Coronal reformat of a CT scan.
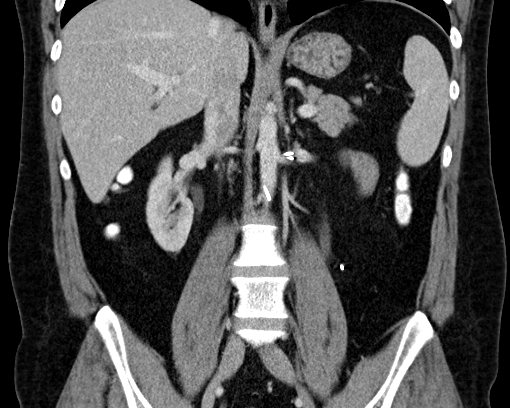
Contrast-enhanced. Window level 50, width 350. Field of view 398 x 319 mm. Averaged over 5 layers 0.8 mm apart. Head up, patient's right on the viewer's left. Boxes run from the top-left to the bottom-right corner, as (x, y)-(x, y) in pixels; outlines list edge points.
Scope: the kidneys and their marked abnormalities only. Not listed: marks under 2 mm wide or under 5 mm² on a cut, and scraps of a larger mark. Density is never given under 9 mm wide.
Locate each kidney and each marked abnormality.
Right kidney (144, 156)-(196, 255). No left kidney on this image.
The right kidney shows no marked abnormality here.